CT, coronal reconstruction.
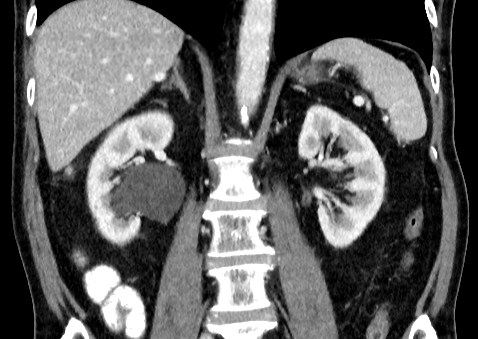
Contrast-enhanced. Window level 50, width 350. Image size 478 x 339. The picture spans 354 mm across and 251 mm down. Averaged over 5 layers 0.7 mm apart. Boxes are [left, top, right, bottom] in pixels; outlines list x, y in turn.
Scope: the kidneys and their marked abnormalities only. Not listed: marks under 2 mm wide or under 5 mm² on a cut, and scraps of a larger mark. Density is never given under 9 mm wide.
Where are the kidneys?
Right kidney tissue: outline [156, 112, 167, 115, 172, 121, 172, 136, 169, 143, 165, 148, 155, 147, 152, 149, 139, 150, 124, 166, 118, 167, 112, 173, 110, 178, 112, 183, 110, 193, 110, 202, 114, 212, 123, 218, 138, 216, 140, 219, 137, 235, 131, 241, 124, 245, 115, 245, 107, 240, 100, 231, 98, 223, 89, 206, 87, 185, 89, 167, 97, 150, 108, 133, 114, 127, 133, 117, 146, 113]. Left kidney tissue: outline [314, 105, 326, 106, 359, 127, 374, 145, 383, 162, 385, 169, 384, 198, 378, 212, 361, 235, 352, 244, 345, 248, 336, 248, 327, 241, 319, 223, 318, 209, 320, 206, 324, 206, 330, 209, 336, 216, 337, 216, 342, 212, 342, 208, 344, 206, 350, 206, 352, 204, 352, 200, 355, 195, 350, 190, 349, 183, 353, 179, 354, 170, 344, 160, 343, 157, 346, 152, 339, 141, 337, 139, 334, 139, 330, 135, 323, 139, 323, 150, 314, 158, 309, 160, 301, 158, 298, 152, 299, 137, 303, 128, 304, 121, 306, 119, 307, 112, 310, 107].
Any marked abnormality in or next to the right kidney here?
No. The right kidney shows no marked abnormality here.
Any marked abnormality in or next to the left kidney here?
No. No focal abnormality is marked in the left kidney on this image.